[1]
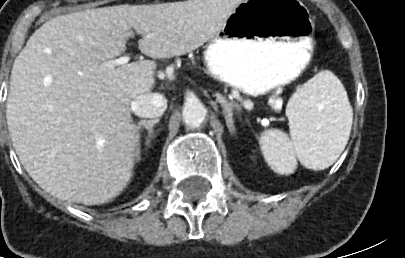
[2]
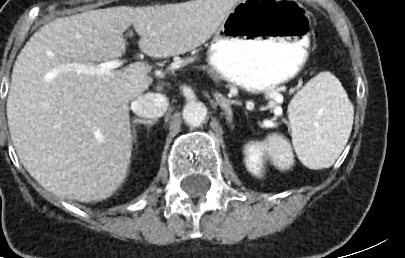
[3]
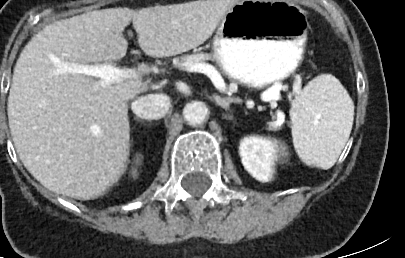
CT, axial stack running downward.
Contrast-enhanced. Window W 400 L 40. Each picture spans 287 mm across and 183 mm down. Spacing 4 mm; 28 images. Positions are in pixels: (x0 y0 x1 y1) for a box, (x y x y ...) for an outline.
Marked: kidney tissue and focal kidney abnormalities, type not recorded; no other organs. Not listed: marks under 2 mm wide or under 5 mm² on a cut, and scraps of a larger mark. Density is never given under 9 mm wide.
The left kidney comes into view on image 2. On image 2, left kidney (243 140 267 178). No focal abnormality is marked on images 1 to 3.
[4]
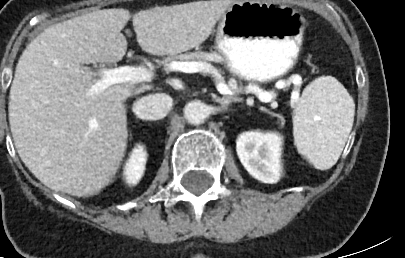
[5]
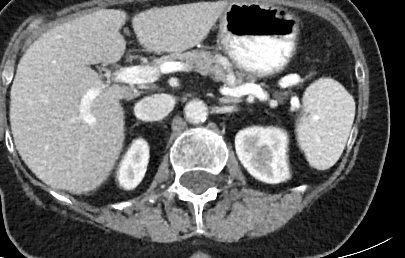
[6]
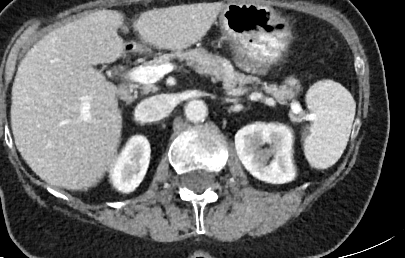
The right kidney comes into view on image 4. On image 4, right kidney (122 142 149 187) and left kidney (234 130 284 186). No focal abnormality is marked on images 4 to 6.
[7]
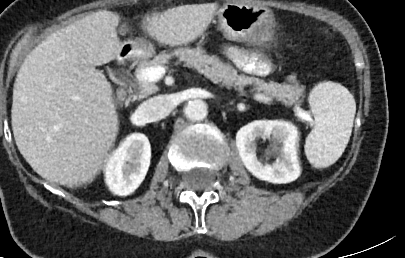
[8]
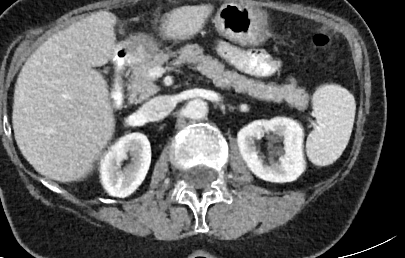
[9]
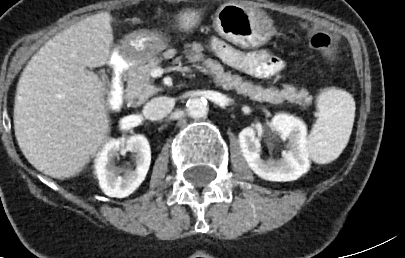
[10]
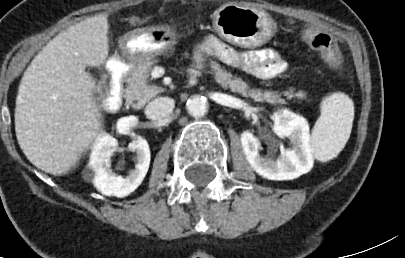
Image 7: right kidney (103 131 153 198) and left kidney (234 119 303 186). The right kidney shows a focal abnormality that goes on past image 10. The left kidney shows a focal abnormality that goes on past image 10.
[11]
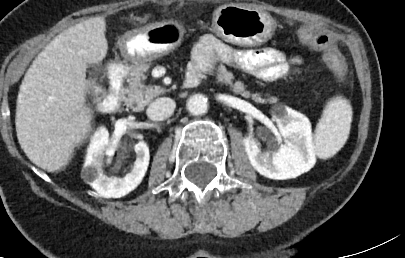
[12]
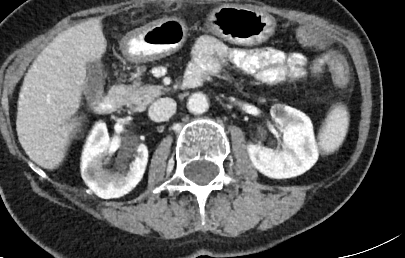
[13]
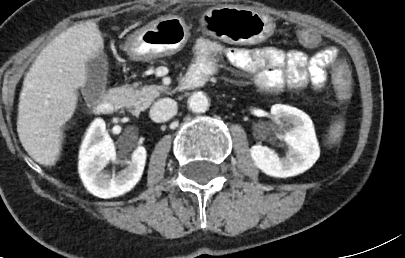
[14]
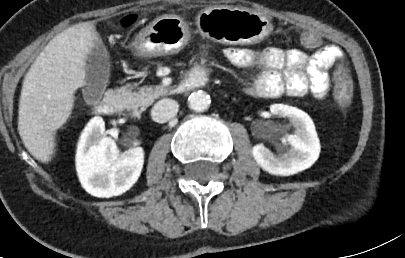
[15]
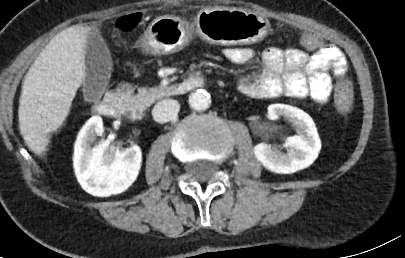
On image 14, right kidney (74 115 147 200) and left kidney (251 102 322 178). The left kidney has a focal abnormality of 12 x 11 mm, anterior mid portion, seen from image 10 to 12; on image 11 it is at (269 102 288 119); about 15 HU inside, near water density, lower than the kidney tissue beside it (about 160 HU). 13 x 13 mm focal abnormality of the right kidney, lateral part, at the junction of the mid portion and upper pole, on images 10 to 12, widest on image 11 at (81 164 100 185); mean about 15 HU, hypodense to the adjacent parenchyma (145 HU).
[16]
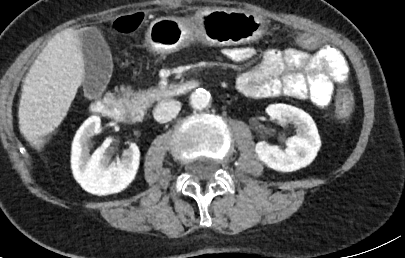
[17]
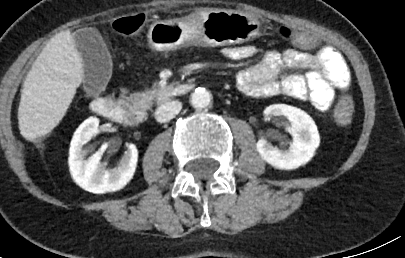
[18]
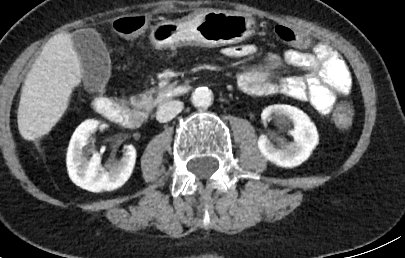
Image 18: right kidney (65 118 138 193) and left kidney (256 102 321 168). No focal abnormality is marked on images 16 to 18.
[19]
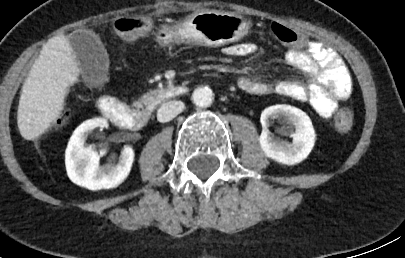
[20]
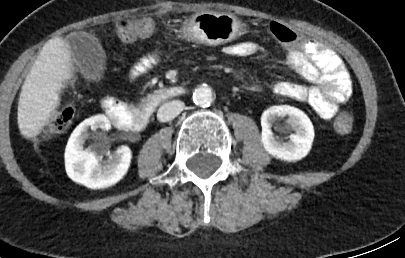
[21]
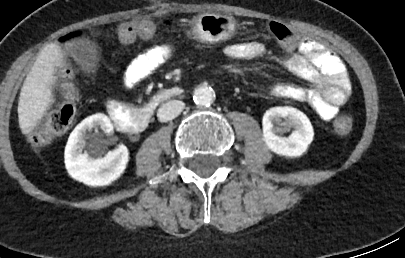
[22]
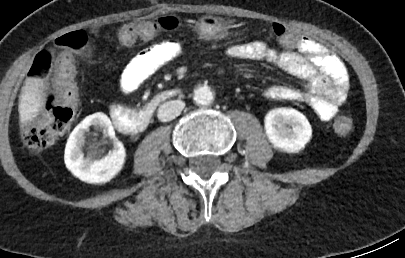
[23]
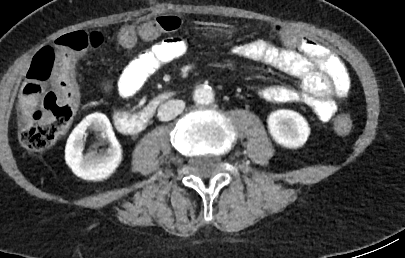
On image 19, right kidney (63 117 135 192) and left kidney (257 102 318 166). Images 19 to 23: no focal abnormality recorded.
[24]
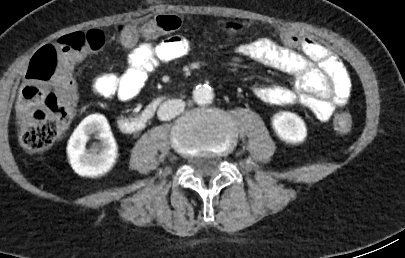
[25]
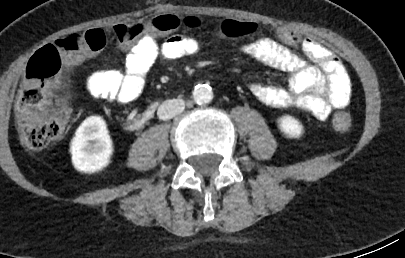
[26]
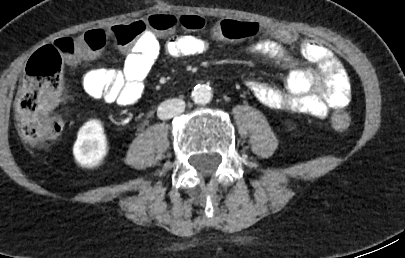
Image 26: right kidney (72 120 109 168). Images 24 to 26: no focal abnormality recorded. Left kidney: last seen on image 25.
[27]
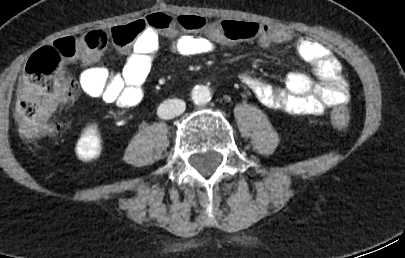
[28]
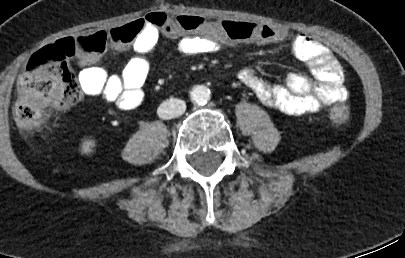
On image 27, right kidney (75 125 103 162). Images 27 to 28: no focal abnormality recorded. The right kidney ends on image 27.
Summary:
The right kidney measures about 11 cm from pole to pole (tissue volume about 100 mL), with one marked focal abnormality.
The left kidney measures about 10.5 cm from pole to pole (tissue volume about 100 mL), with one marked focal abnormality.